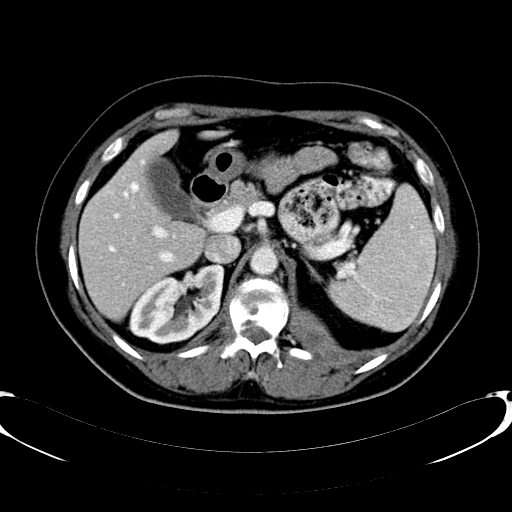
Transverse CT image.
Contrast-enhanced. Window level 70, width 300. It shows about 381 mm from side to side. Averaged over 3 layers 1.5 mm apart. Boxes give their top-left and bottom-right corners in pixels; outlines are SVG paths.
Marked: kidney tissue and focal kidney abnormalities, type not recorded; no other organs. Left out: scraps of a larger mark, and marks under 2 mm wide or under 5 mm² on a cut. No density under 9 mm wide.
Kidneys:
The right renal parenchyma is at x1=128 y1=263 x2=226 y2=346. This cut lies at the very end of the left kidney.
The right kidney shows no marked focal lesion here.